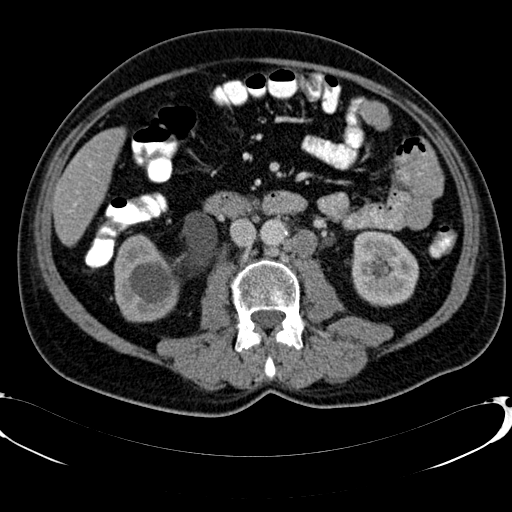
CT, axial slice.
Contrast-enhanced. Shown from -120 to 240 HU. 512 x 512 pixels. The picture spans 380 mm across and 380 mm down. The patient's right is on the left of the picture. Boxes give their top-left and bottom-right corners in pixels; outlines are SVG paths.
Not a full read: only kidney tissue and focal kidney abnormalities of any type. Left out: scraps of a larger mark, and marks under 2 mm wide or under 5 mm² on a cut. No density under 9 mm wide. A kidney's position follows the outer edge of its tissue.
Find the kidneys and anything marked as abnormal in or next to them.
The right renal parenchyma is at x1=113 y1=233 x2=181 y2=323; the slice crosses its lower third. The left renal parenchyma is at x1=350 y1=229 x2=421 y2=308; the slice crosses its lower third.
No lesion is recorded in either kidney on this cut.